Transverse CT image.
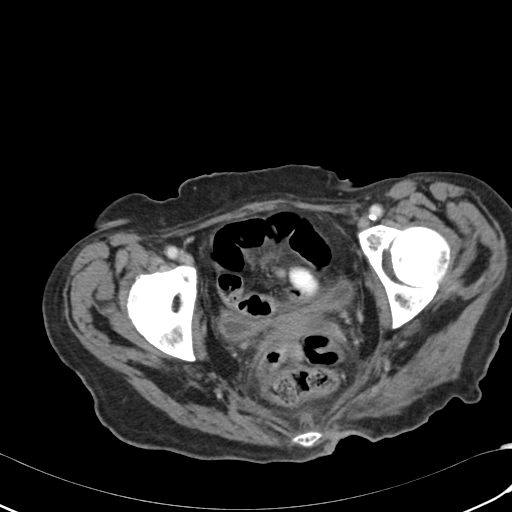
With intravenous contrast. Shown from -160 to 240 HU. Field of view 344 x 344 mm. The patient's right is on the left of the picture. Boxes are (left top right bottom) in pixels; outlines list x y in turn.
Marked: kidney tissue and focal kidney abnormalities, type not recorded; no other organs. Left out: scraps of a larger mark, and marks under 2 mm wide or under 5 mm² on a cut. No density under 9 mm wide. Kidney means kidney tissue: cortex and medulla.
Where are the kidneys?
The slice lies below the level of the kidneys, by about 15 cm; no kidney tissue is cut.
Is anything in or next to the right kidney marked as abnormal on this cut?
No.
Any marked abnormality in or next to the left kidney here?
No.